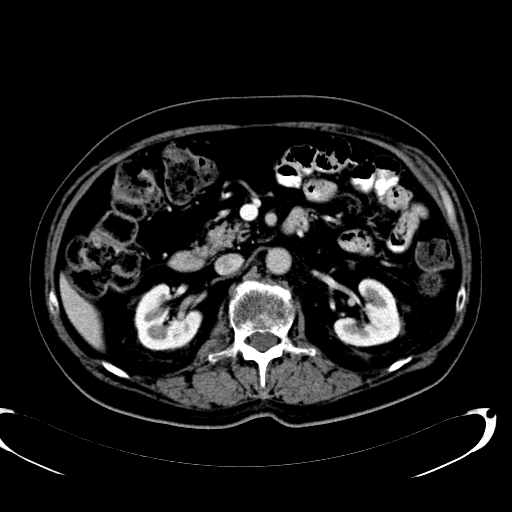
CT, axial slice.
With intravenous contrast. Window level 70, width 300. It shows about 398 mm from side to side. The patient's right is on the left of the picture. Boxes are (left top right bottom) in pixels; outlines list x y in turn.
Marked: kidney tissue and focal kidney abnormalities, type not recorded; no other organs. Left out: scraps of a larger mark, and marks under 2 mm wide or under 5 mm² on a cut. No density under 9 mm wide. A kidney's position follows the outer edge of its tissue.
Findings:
Right kidney (133 282 204 352), at the level of its interpolar region. The left renal parenchyma is at (332 277 402 348), cut through its interpolar region.
No lesion is recorded in either kidney on this cut.